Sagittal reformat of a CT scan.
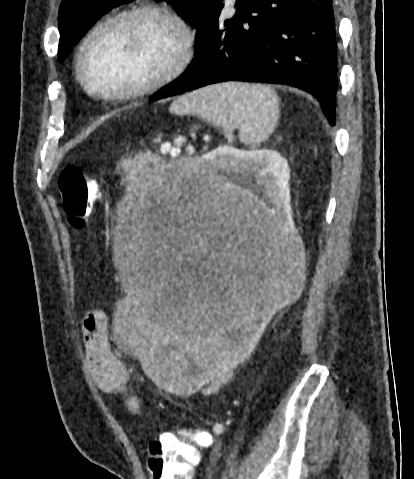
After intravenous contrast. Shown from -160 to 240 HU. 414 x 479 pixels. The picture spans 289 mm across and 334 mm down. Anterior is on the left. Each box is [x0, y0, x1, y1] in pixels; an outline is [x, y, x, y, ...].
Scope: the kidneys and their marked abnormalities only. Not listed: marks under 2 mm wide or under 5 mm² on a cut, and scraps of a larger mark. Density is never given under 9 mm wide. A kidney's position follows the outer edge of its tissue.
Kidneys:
Left kidney tissue: outline [221, 144, 228, 144, 235, 150, 274, 149, 287, 160, 291, 174, 290, 204, 293, 214, 293, 227, 288, 227, 283, 221, 276, 217, 273, 217, 269, 211, 269, 208, 262, 203, 258, 202, 254, 194, 250, 193, 247, 190, 233, 186, 232, 183, 228, 181, 226, 178, 223, 178, 217, 174, 213, 168, 207, 167, 202, 162, 199, 161, 201, 155, 208, 153].
- The left kidney has a focal lesion of 168 by 136 mm, outline [176, 156, 199, 156, 199, 160, 201, 162, 203, 162, 206, 166, 213, 167, 218, 174, 220, 174, 224, 178, 228, 178, 228, 180, 231, 181, 233, 185, 249, 190, 253, 194, 255, 194, 259, 202, 262, 202, 269, 207, 269, 210, 274, 217, 277, 217, 282, 221, 285, 221, 289, 227, 294, 227, 299, 231, 306, 254, 305, 281, 302, 288, 301, 296, 294, 303, 288, 304, 282, 308, 273, 317, 265, 333, 261, 337, 259, 343, 251, 353, 232, 371, 232, 379, 230, 381, 226, 383, 207, 383, 189, 397, 183, 397, 162, 389, 146, 373, 139, 363, 131, 355, 125, 353, 120, 348, 117, 347, 117, 343, 113, 337, 113, 327, 117, 309, 123, 301, 122, 298, 126, 294, 122, 291, 123, 284, 118, 274, 118, 270, 114, 261, 114, 210, 132, 184, 139, 177, 140, 172, 148, 166, 157, 163, 164, 163]; about 55 HU inside, similar to the adjacent parenchyma (45 HU).